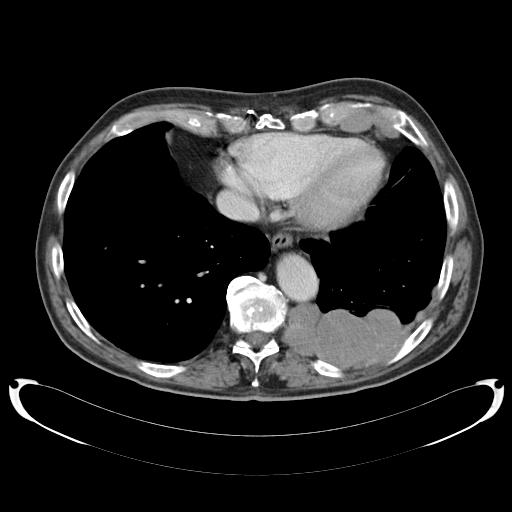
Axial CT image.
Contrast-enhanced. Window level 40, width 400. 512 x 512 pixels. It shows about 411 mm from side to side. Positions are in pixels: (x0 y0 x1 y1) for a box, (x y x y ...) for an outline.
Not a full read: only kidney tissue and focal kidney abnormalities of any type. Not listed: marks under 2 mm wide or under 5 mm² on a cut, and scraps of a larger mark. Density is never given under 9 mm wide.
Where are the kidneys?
This slice is about 6 cm above the level of the kidneys and shows no kidney.
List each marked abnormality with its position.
None.